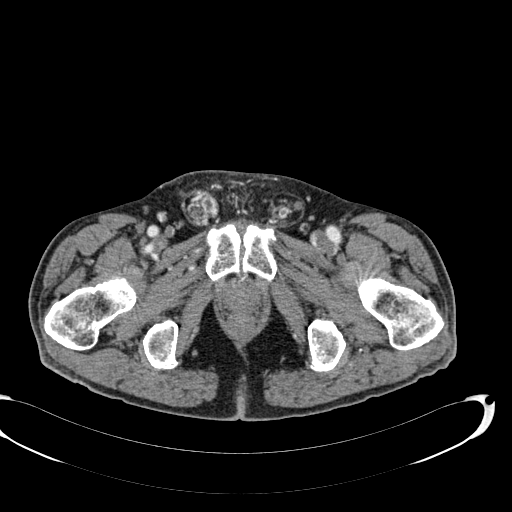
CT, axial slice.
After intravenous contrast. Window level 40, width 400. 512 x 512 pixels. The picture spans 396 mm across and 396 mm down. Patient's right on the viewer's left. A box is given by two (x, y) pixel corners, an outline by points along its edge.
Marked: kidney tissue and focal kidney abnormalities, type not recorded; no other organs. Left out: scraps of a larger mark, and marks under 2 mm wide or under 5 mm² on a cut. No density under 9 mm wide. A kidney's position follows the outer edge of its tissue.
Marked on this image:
The slice lies below the level of the kidney, by roughly 19 cm; no kidney tissue is cut.